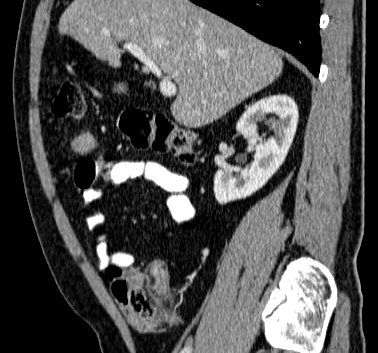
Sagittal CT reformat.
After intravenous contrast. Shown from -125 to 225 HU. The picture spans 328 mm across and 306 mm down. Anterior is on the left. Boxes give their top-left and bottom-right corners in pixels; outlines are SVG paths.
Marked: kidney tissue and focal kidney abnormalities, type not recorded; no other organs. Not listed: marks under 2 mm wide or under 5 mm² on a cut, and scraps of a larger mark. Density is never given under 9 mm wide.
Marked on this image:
Right kidney tissue: outline M272 95H288L295 100L299 109L297 131L286 159L270 180L257 192L248 197H242L240 199L229 201L226 204H221L214 194V175L219 170L230 175H239L244 171H247L254 160L255 148L242 135L236 131V123L240 116L259 99L269 97Z.
No focal abnormality is marked in the right kidney on this image.